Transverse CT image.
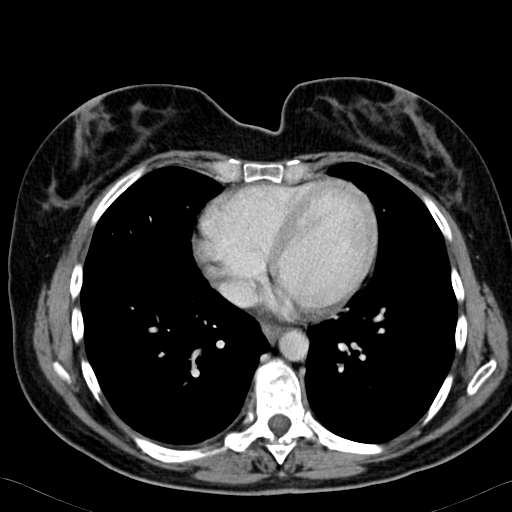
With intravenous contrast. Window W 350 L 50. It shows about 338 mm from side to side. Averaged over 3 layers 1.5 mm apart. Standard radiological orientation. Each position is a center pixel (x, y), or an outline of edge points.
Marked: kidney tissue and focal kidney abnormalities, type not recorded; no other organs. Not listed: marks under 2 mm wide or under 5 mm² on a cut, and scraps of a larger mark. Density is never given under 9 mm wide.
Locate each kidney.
The slice lies above the level of the kidneys, by roughly 7 cm; no kidney tissue is cut.
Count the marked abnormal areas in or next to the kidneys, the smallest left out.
None.